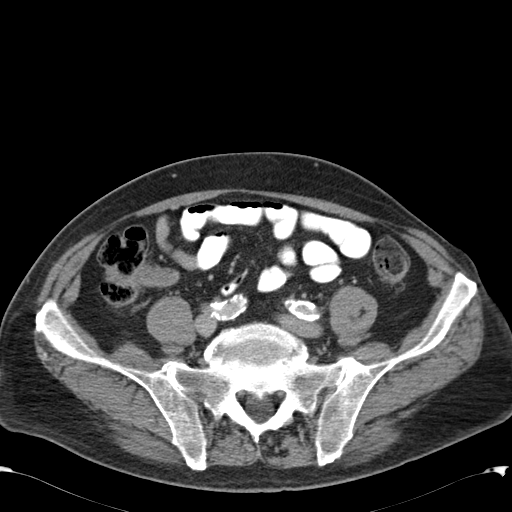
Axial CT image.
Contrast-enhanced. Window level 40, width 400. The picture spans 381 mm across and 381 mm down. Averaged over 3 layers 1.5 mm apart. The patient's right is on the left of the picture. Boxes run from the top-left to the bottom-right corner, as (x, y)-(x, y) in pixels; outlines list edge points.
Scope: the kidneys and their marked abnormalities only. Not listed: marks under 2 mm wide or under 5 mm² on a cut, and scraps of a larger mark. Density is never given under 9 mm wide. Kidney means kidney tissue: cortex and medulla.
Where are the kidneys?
This slice is about 8 cm below the level of the kidneys and shows no kidney.
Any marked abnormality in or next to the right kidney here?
No.
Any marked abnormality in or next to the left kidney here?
No.